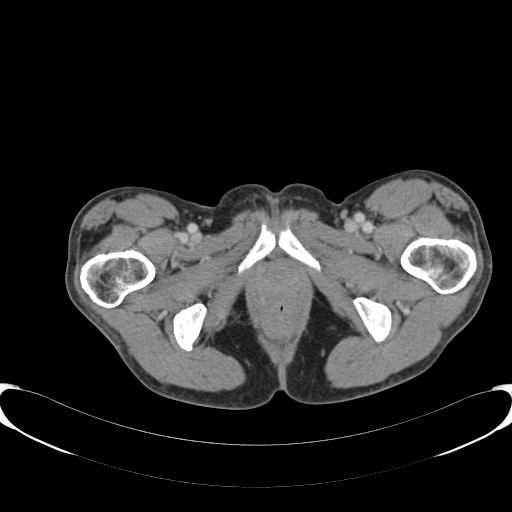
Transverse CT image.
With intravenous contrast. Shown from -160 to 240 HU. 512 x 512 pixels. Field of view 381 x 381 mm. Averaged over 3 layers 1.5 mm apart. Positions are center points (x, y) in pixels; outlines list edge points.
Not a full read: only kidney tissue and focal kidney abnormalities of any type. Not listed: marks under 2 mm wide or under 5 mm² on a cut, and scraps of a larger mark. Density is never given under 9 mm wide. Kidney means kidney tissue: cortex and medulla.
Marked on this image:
No kidney is on this slice, which lies about 17 cm below the level of the kidneys.